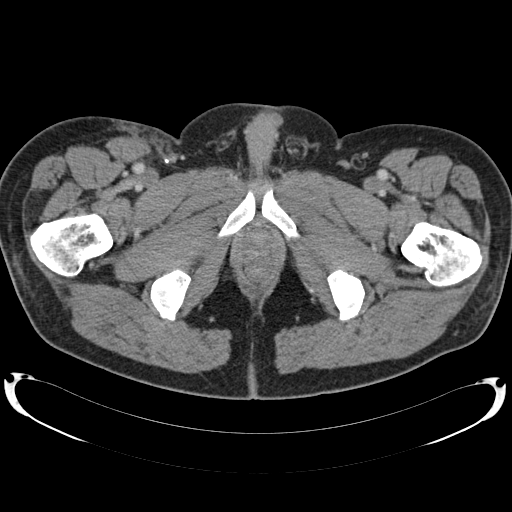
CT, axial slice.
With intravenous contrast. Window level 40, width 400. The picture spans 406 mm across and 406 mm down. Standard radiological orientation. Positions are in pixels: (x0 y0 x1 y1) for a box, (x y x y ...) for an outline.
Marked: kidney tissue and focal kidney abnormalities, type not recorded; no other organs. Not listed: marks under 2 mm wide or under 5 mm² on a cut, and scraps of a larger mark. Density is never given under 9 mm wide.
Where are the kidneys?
No kidney is on this slice, which lies about 23 cm below the level of the kidneys.
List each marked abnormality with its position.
None.